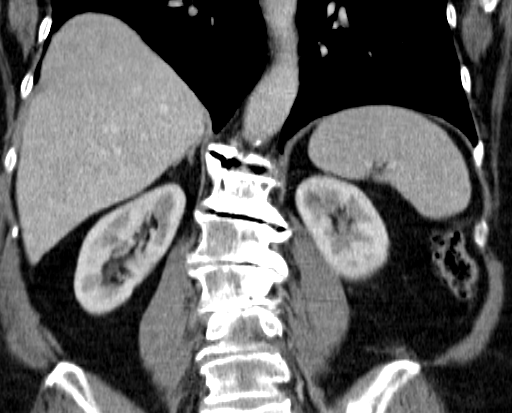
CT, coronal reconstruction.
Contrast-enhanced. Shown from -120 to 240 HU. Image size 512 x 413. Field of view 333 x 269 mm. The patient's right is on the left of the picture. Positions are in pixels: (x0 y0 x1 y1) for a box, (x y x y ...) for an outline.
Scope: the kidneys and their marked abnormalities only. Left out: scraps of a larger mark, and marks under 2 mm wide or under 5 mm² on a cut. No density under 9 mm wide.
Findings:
Right kidney tissue: outline (168 182 177 183 185 195 186 204 175 236 165 255 135 287 128 300 121 306 106 314 93 314 86 310 78 301 74 290 74 277 77 270 78 258 80 255 81 247 87 235 100 219 120 205 124 205 129 201 134 200 154 188 164 185). Left kidney tissue: outline (317 175 336 178 343 182 349 182 355 185 364 192 380 215 386 229 389 241 388 255 384 264 372 274 367 275 365 277 361 277 356 280 347 279 338 274 327 263 314 239 304 225 296 203 297 189 304 180).
| Finding and side | Description | Size on this cut | Attenuation | Position |
|---|---|---|---|---|
| focal lesion, left kidney | only its edge is cut here | - | - | (307 191 322 205) |
The right kidney shows no marked focal lesion here.